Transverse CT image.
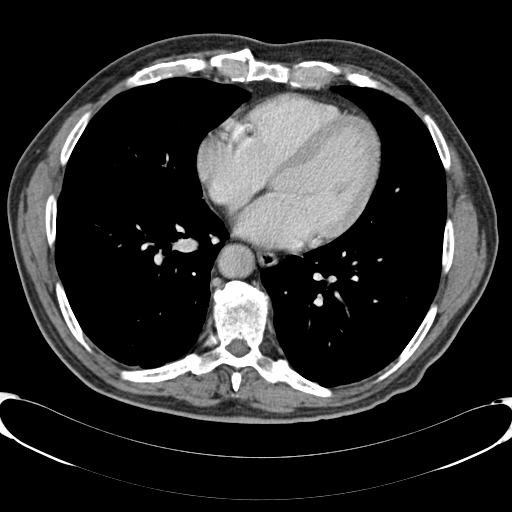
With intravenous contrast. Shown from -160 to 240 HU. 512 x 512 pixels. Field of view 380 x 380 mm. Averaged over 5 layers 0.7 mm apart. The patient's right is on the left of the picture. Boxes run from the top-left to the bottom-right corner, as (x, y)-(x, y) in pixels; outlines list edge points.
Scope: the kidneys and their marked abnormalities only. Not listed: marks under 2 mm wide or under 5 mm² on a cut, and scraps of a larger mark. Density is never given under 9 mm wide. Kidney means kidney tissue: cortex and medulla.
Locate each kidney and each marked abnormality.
The slice lies above the level of the kidneys, by about 10 cm; no kidney tissue is cut.